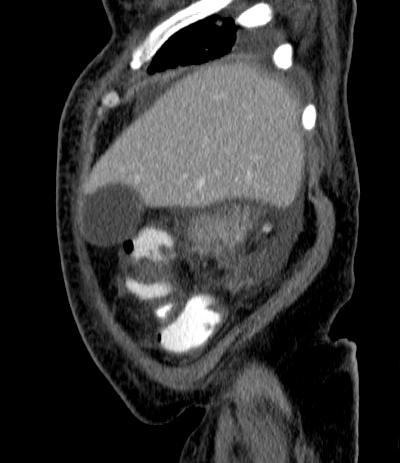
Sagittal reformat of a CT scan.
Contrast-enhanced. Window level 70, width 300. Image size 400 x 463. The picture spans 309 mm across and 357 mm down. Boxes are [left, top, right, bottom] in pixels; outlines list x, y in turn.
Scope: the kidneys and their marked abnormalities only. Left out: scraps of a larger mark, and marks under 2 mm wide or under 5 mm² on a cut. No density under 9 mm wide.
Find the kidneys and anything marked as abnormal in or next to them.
No right kidney tissue is outlined on this cut, only the focal lesion.
[{"finding": "focal lesion", "kidney": "right", "size": "6.4 x 3.4 cm", "density": "mean about 55 HU", "location": "outline [236, 203, 243, 203, 241, 206, 242, 207, 252, 208, 265, 213, 258, 215, 263, 219, 258, 225, 257, 229, 265, 234, 263, 237, 246, 239, 245, 241, 247, 244, 245, 245, 220, 245, 214, 243, 208, 244, 207, 245, 209, 246, 231, 247, 234, 250, 207, 251, 203, 247, 196, 246, 197, 244, 191, 239, 192, 237, 190, 234, 184, 233, 190, 229, 186, 227, 188, 222, 198, 220, 203, 217, 203, 214, 206, 214, 214, 210, 224, 210, 238, 207, 239, 206]"},
{"finding": "focal lesion", "kidney": "right", "size": "2.8 x 1.3 cm", "density": "average density 35 HU", "location": "[222, 278, 260, 294]"},
{"finding": "focal lesion", "kidney": "right", "size": "1.8 x 1.0 cm", "location": "[237, 256, 261, 270]"}]